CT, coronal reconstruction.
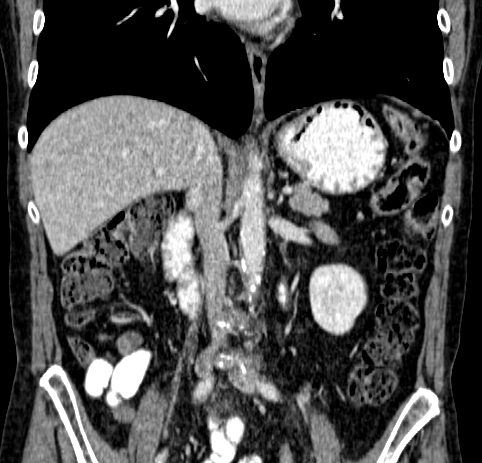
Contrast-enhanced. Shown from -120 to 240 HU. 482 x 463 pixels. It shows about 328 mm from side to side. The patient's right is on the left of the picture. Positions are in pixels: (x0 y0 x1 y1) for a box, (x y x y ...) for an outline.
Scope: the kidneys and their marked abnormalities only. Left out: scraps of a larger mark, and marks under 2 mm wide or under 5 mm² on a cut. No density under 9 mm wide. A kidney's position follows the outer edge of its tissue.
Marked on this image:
The right kidney is not seen on this cut. Left kidney tissue: outline (328 265 344 265 348 269 362 276 364 280 365 306 356 314 351 329 343 335 333 335 321 327 316 322 310 307 309 287 312 274 318 267 326 267).
No lesion is recorded in the left kidney on this cut.